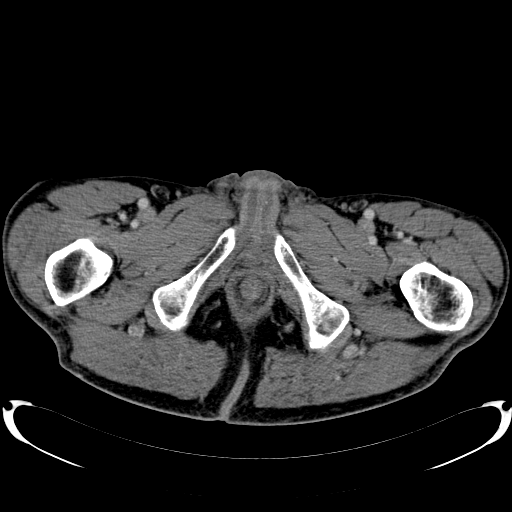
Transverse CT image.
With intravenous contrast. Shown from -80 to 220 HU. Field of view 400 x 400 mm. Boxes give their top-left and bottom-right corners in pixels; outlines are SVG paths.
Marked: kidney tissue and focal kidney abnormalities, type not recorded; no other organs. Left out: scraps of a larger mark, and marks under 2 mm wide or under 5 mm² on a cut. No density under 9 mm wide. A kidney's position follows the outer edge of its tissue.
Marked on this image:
This slice is about 20 cm below the level of the kidneys and shows no kidney.